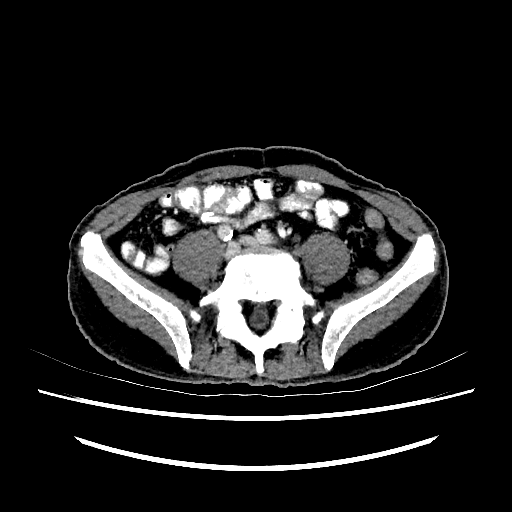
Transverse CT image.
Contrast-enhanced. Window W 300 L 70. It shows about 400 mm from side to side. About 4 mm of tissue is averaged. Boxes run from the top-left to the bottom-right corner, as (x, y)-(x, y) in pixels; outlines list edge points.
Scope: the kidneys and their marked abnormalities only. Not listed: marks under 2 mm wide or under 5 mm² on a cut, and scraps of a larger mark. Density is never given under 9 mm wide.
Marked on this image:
This slice is roughly 5 cm below the level of the kidneys and shows no kidney.